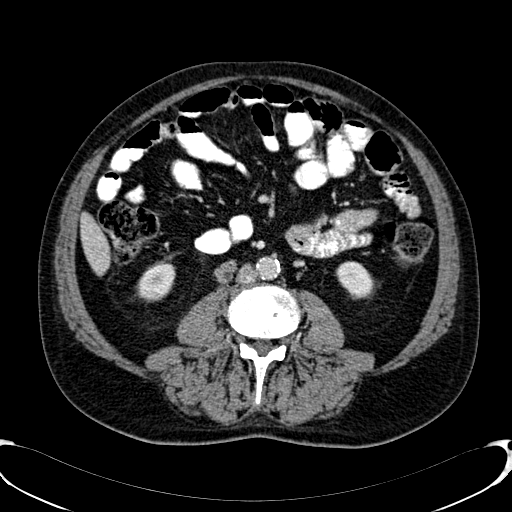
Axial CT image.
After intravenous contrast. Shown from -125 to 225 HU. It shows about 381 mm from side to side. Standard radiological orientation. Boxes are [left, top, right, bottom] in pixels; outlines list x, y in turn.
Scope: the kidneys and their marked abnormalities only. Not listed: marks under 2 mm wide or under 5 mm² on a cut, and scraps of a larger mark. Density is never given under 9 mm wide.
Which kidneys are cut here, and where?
Right kidney tissue: outline [159, 263, 169, 263, 170, 265, 173, 266, 176, 273, 175, 284, 173, 285, 171, 292, 167, 296, 162, 298, 161, 300, 149, 301, 138, 294, 138, 282, 140, 281, 142, 275, 146, 270, 150, 269, 153, 266, 158, 265], cut through its lower pole. Left kidney tissue: outline [345, 262, 359, 263, 371, 275, 374, 286, 372, 287, 372, 292, 370, 296, 364, 298, 352, 297, 348, 291, 341, 285, 339, 278, 337, 277, 337, 269], cut through its lower pole.
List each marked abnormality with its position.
No focal abnormality is marked in either kidney on this image.